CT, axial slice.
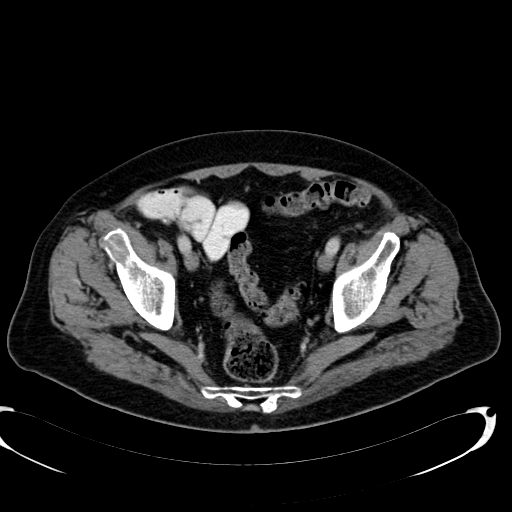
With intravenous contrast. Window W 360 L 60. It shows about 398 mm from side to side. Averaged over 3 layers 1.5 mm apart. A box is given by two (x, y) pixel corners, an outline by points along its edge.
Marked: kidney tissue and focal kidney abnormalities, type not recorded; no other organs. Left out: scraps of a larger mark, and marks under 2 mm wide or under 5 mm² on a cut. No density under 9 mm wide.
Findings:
The slice lies below the level of the kidneys, by roughly 15 cm; no kidney tissue is cut.